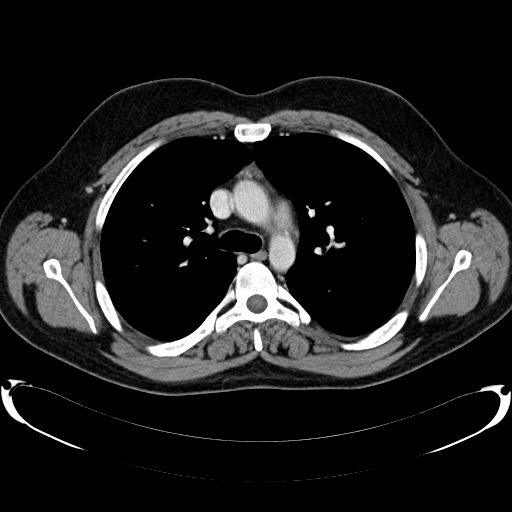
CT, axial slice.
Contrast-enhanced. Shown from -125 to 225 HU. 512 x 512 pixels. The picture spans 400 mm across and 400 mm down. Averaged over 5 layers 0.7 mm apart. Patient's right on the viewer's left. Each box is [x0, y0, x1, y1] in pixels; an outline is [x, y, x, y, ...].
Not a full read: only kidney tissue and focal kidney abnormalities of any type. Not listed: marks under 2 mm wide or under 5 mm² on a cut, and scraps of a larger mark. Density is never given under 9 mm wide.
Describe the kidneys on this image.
No kidney is on this slice, which lies roughly 19 cm above the level of the kidneys.